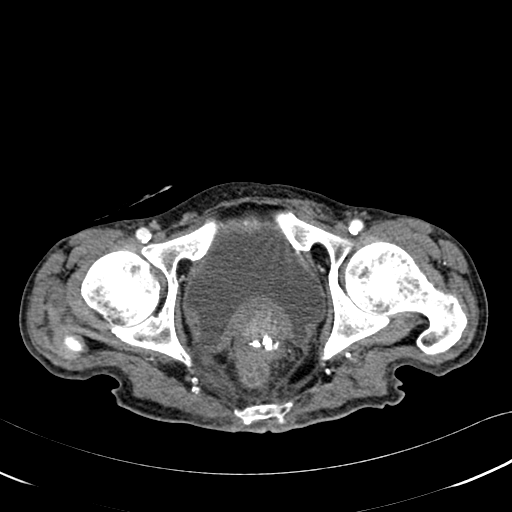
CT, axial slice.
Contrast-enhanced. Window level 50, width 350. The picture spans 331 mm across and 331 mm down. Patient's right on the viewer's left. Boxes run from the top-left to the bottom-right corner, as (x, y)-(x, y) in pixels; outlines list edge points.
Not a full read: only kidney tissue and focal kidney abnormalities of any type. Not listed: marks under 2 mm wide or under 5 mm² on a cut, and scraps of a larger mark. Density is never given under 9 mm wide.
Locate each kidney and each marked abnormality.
The slice lies below the level of the kidneys, by roughly 19 cm; no kidney tissue is cut.